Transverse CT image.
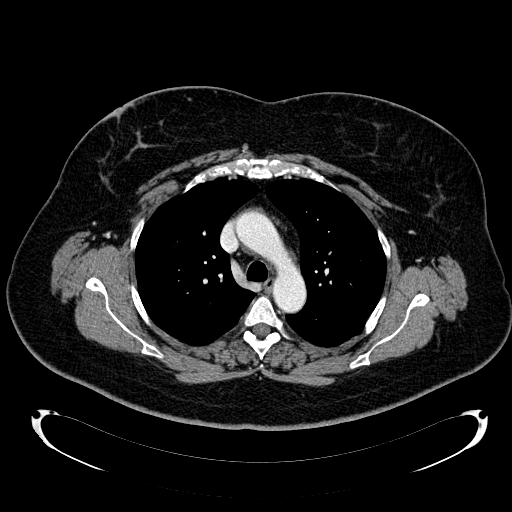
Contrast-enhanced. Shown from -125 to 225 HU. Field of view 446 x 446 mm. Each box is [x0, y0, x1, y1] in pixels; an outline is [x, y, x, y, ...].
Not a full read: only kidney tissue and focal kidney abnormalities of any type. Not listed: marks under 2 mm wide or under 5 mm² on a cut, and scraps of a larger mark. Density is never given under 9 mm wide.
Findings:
No kidney is on this slice, which lies about 19 cm above the level of the kidneys.